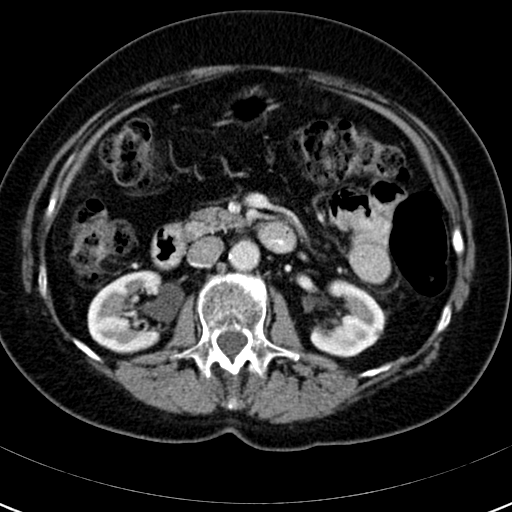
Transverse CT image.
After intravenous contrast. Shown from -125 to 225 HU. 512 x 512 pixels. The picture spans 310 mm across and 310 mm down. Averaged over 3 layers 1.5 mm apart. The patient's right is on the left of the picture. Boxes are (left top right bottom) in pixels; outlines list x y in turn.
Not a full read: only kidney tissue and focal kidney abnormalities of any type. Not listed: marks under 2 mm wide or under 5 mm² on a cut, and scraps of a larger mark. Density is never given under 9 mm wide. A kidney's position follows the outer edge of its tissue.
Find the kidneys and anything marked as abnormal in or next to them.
Right kidney (85 269 161 352). Left kidney tissue: (308 280 387 358), cut through its interpolar region.
- The left kidney has a focal abnormality of 6 mm, lateral part, at (373 329 384 337).
The right kidney shows no marked focal abnormality here.